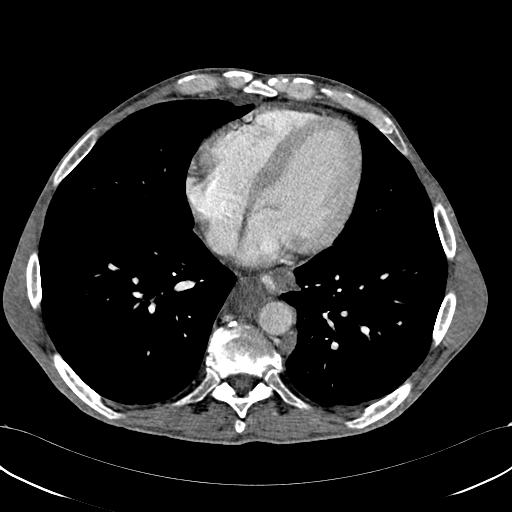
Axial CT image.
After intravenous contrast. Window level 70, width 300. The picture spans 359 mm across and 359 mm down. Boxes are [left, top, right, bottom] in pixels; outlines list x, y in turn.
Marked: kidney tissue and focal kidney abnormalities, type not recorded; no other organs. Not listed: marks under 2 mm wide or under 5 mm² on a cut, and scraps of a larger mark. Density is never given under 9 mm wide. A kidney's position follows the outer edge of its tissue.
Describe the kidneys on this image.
The slice lies above the level of the kidney, by about 13 cm; no kidney tissue is cut.